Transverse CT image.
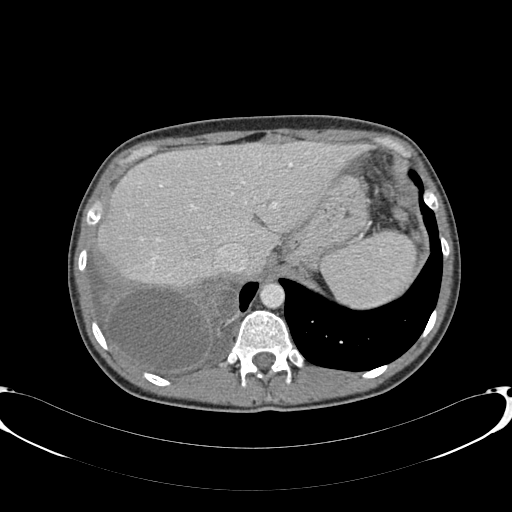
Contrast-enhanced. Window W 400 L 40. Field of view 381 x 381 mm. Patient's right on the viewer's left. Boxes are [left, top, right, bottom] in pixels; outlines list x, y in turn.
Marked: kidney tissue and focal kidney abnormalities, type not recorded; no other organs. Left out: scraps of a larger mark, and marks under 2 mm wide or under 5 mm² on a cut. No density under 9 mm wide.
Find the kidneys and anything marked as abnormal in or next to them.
This slice is less than 3 cm above the level of the kidneys and shows no kidney.